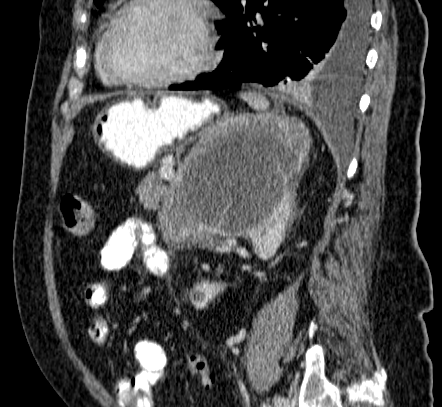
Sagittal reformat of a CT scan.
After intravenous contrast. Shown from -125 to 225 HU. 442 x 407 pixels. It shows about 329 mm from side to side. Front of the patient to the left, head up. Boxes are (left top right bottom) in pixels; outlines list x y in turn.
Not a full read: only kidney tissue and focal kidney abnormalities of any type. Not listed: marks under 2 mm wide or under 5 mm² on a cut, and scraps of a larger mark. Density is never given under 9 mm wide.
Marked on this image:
Left kidney tissue: in two parts, outline (199 282 215 282 221 287 220 292 206 306 204 306 202 308 198 308 196 306 194 306 193 303 190 300 191 297 189 293 193 292 191 295 195 300 203 300 206 297 206 294 204 292 200 292 198 290 193 290 193 287) and outline (286 195 294 196 294 207 292 209 291 220 288 223 284 238 280 243 275 254 271 258 259 258 255 252 249 234 256 230 258 226 260 226 263 222 270 218 271 214 276 208 280 206 280 202).
13.4 x 8.0 cm mass next to the left kidney, outline (264 111 275 111 277 113 282 113 290 117 295 117 296 119 301 121 307 131 309 141 309 148 300 166 300 169 289 180 283 200 271 216 259 226 257 230 252 230 242 236 224 236 222 240 219 240 217 242 210 242 208 244 202 244 200 246 171 244 164 240 165 237 159 224 159 212 161 209 162 202 176 174 176 171 190 149 198 142 206 131 212 129 213 127 225 121 232 115 235 115 237 113 262 113); more likely adrenal than renal; average density 35 HU, darker than the nearby kidney tissue (about 100 HU).
The left kidney has a lesion of 1.1 x 0.7 cm, at (190 289 207 301).